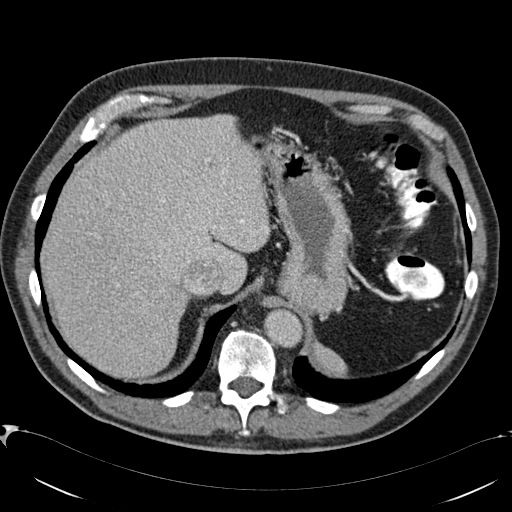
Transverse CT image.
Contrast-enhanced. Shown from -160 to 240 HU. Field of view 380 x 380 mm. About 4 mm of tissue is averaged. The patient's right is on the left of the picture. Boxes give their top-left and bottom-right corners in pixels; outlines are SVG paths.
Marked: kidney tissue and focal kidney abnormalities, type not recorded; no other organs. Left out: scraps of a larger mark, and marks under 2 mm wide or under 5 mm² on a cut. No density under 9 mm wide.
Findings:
The slice lies above the level of the kidney, by about 3 cm; no kidney tissue is cut.